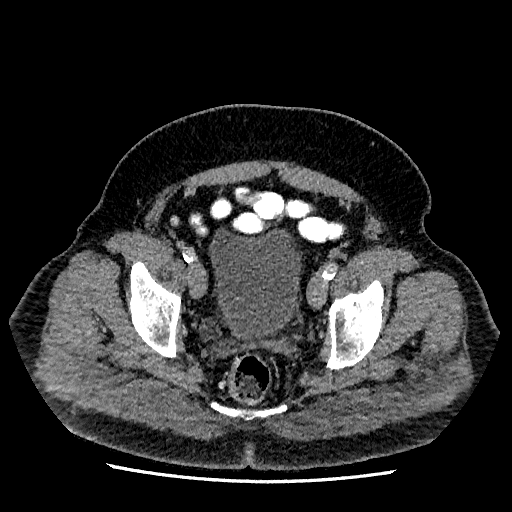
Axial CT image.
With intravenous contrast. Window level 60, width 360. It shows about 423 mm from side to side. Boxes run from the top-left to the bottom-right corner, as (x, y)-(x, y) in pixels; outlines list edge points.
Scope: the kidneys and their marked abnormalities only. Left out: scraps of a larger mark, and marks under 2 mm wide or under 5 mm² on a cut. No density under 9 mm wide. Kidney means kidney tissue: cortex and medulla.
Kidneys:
The slice lies below the level of the kidneys, by about 11 cm; no kidney tissue is cut.